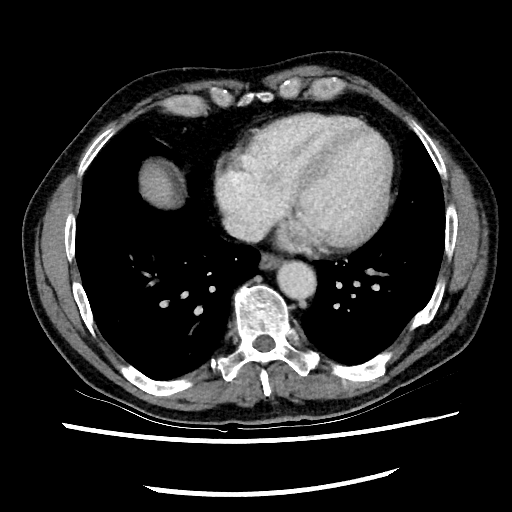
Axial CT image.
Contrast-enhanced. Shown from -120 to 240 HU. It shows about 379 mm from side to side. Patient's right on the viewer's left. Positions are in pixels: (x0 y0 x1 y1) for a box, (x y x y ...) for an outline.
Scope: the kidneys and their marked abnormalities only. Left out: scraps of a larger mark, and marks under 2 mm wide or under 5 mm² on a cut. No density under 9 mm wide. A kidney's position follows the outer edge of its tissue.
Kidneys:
No kidney is on this slice, which lies roughly 9 cm above the level of the kidneys.